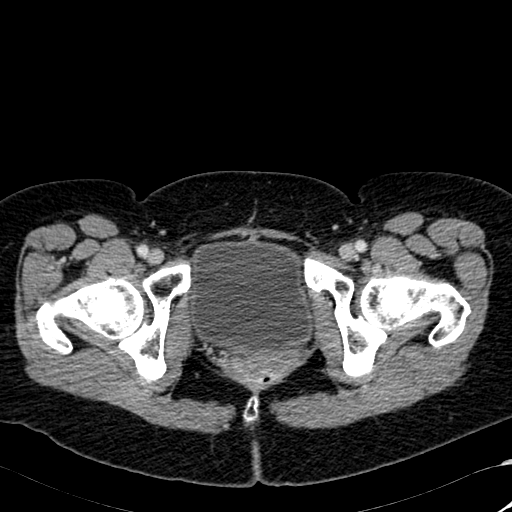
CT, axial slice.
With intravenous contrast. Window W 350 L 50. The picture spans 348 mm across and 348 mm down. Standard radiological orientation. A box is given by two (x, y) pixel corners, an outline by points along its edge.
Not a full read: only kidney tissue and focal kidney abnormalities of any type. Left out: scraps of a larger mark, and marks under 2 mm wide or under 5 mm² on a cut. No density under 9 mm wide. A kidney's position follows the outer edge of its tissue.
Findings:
This slice is roughly 15 cm below the level of the kidneys and shows no kidney.